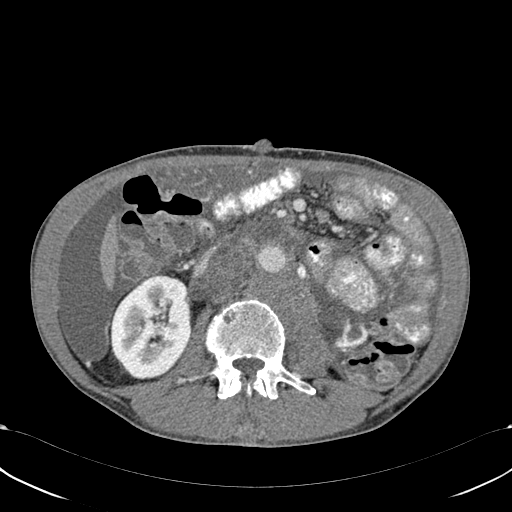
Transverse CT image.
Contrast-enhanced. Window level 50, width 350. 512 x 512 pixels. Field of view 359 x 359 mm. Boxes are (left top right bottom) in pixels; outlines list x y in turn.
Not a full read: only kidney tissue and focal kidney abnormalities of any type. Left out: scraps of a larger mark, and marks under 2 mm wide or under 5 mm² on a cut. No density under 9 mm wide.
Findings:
The right renal parenchyma is at (110 275 193 380), at the level of its middle third. The left renal fossa holds no kidney.
No abnormality is recorded in the right kidney on this cut.